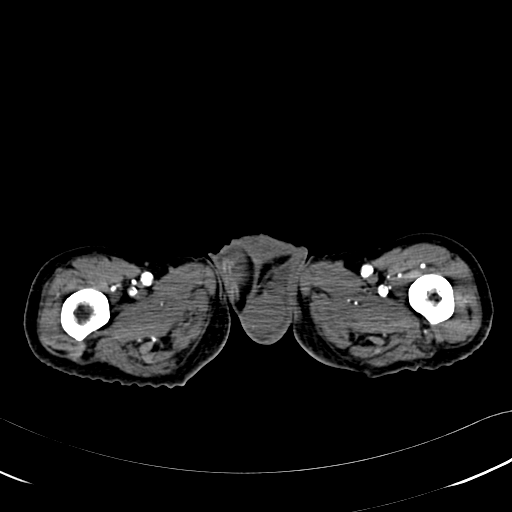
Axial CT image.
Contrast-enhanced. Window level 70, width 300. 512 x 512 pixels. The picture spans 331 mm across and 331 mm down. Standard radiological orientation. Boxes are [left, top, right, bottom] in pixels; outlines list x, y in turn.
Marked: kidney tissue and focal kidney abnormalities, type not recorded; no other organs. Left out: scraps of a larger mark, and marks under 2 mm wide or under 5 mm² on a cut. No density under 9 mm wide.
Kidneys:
This slice is about 27 cm below the level of the kidneys and shows no kidney.